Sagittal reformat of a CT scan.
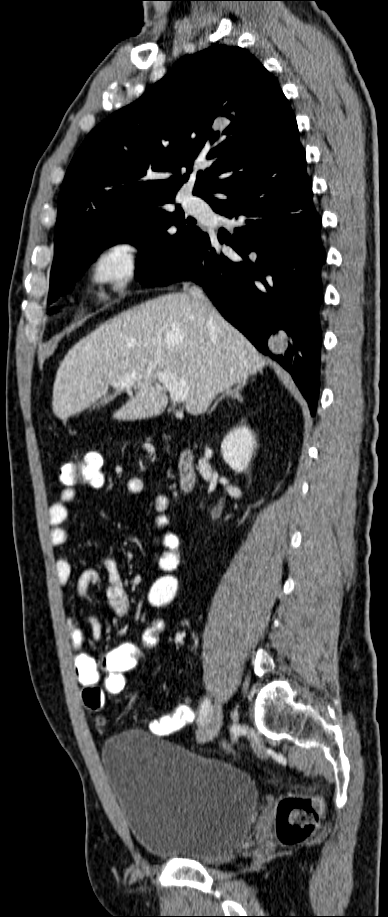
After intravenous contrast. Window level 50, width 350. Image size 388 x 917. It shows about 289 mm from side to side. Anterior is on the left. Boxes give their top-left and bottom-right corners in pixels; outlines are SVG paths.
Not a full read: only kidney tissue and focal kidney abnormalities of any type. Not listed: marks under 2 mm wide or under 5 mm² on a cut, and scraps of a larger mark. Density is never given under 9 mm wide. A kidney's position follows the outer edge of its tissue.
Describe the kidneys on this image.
Right kidney x1=220 y1=423 x2=259 y2=474.
No abnormality is recorded in the right kidney on this cut.